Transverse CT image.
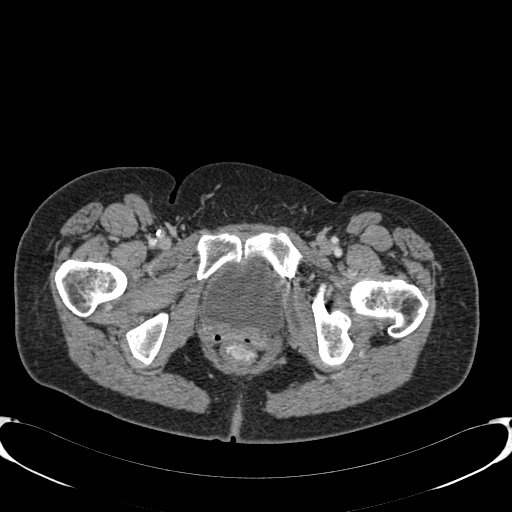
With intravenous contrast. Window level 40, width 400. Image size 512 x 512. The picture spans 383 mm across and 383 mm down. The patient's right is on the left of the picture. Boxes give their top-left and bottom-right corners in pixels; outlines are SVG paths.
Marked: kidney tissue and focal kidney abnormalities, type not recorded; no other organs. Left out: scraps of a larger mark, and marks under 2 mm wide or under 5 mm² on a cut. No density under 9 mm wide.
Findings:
The slice lies below the level of the kidneys, by about 18 cm; no kidney tissue is cut.